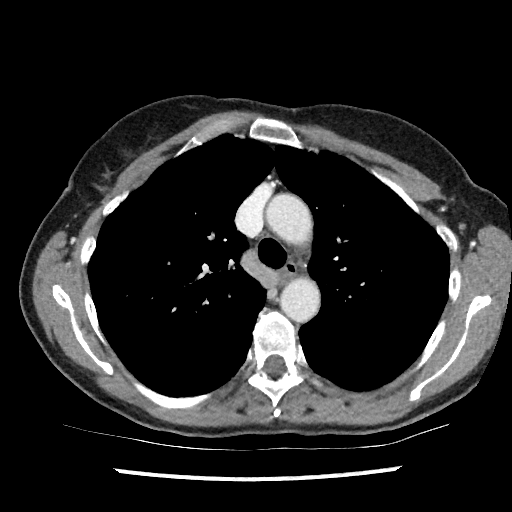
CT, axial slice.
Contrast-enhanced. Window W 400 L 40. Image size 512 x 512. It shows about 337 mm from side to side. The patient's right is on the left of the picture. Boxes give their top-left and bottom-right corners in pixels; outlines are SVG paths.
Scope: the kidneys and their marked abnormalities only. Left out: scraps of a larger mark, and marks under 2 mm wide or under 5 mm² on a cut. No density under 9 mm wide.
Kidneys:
The slice lies above the level of the kidneys, by about 19 cm; no kidney tissue is cut.